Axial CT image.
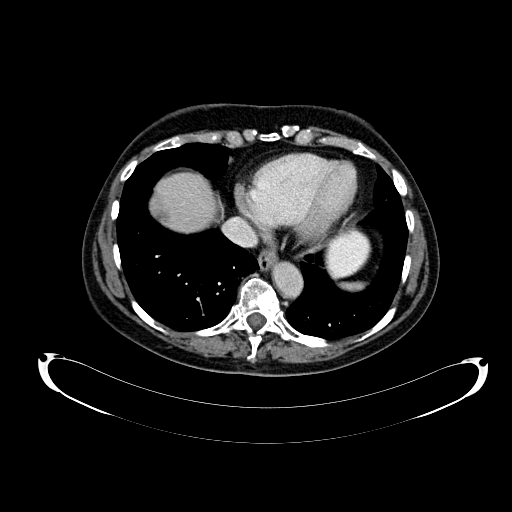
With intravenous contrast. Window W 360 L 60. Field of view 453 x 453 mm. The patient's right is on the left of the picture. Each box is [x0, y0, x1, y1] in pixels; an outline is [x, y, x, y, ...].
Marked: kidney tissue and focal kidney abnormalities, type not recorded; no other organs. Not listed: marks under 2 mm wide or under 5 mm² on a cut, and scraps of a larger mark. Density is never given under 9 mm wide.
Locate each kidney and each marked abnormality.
The slice lies above the level of the kidneys, by roughly 7 cm; no kidney tissue is cut.